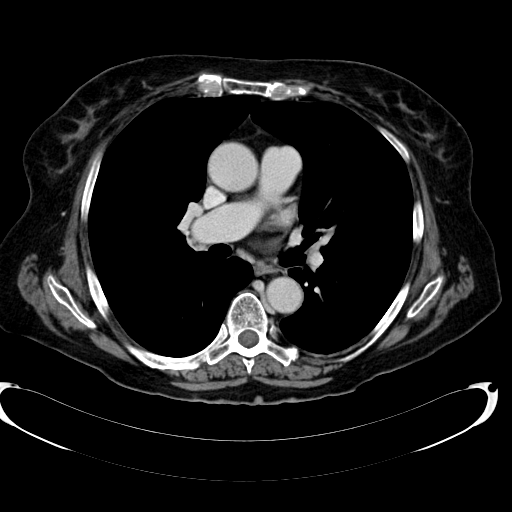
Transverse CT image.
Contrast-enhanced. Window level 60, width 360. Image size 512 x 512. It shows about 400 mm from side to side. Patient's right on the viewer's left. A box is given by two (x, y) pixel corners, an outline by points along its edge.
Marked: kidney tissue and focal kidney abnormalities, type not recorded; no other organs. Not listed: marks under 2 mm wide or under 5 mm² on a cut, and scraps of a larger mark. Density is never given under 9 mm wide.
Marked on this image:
No kidney is on this slice, which lies about 16 cm above the level of the kidneys.